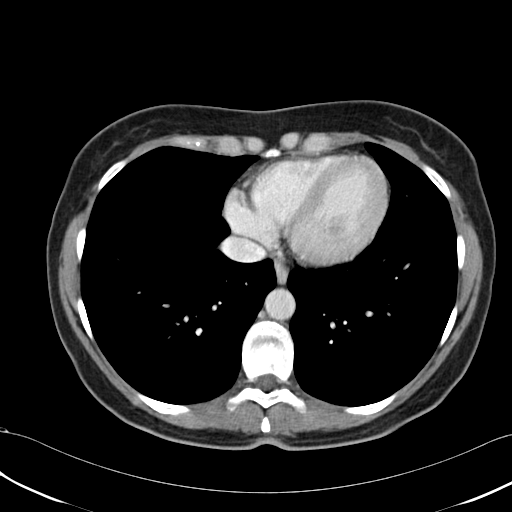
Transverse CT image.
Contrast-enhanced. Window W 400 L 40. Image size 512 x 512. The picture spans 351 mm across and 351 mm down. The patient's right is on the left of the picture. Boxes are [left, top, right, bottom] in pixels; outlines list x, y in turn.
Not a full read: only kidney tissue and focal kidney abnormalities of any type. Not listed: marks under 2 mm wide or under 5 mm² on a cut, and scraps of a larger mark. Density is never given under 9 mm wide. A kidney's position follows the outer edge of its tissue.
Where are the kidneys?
This slice is about 5 cm above the level of the kidneys and shows no kidney.
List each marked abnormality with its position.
None.